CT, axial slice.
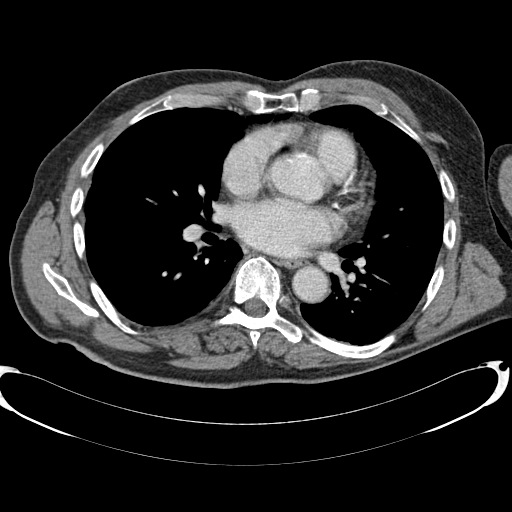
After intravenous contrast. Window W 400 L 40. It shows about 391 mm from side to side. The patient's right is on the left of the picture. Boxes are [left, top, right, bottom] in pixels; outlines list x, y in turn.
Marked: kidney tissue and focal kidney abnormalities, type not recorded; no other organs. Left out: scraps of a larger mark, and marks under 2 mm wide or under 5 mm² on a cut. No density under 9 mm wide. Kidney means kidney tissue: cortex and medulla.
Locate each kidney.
No kidney is on this slice, which lies about 13 cm above the level of the kidneys.
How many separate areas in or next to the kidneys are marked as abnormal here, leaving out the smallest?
None.